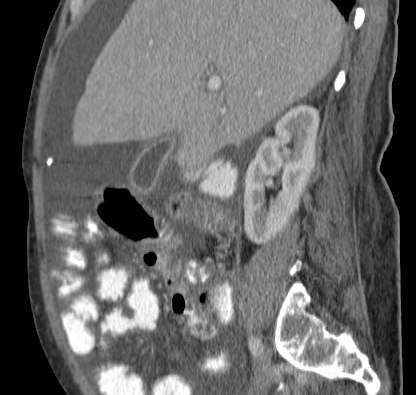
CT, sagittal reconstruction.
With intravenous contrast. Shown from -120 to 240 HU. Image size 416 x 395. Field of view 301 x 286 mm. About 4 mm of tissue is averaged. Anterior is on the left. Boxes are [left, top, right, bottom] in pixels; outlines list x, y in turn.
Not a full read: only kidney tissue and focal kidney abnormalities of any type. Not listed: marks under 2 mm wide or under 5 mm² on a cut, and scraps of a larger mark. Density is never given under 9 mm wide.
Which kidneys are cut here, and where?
Right kidney tissue: outline [303, 101, 308, 102, 310, 105, 313, 106, 319, 112, 320, 116, 316, 145, 316, 167, 311, 177, 310, 183, 300, 200, 298, 209, 292, 216, 290, 222, 285, 229, 272, 242, 266, 246, 255, 246, 248, 239, 244, 227, 245, 178, 247, 171, 252, 160, 255, 158, 256, 152, 262, 142, 274, 134, 276, 125, 280, 119, 289, 110].
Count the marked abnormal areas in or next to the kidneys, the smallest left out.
None.
No focal abnormality is marked in the right kidney on this image.